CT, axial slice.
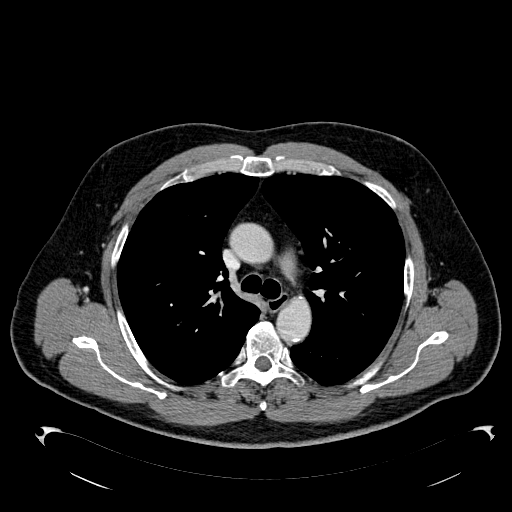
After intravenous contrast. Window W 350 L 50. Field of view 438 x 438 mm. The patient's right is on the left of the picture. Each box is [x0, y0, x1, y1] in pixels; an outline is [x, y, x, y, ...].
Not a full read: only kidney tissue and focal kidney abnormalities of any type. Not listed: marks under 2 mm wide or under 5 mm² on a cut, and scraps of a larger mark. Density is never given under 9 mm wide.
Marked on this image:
The slice lies above the level of the kidneys, by about 19 cm; no kidney tissue is cut.